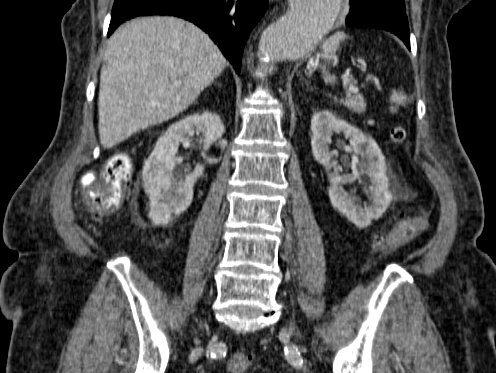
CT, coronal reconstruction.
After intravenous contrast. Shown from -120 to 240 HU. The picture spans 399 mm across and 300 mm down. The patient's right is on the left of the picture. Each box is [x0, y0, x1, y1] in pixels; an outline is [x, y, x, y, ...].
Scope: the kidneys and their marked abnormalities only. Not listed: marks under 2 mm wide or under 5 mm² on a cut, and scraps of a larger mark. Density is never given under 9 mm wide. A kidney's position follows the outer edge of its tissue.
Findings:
Right kidney [141, 110, 226, 230]. The left renal parenchyma is at [309, 108, 392, 231].
Focal abnormality of the right kidney, lower pole, 6 x 4 mm, at [169, 212, 178, 219].
Focal abnormality of the left kidney, at [308, 130, 315, 137]; smaller than 5 mm in this plane.
Focal abnormality of the left kidney, upper pole, at [318, 113, 328, 118].
Left renal focal abnormality, at [338, 191, 344, 197]; under 5 mm on this cut.
The left kidney has a focal abnormality of 8 x 6 mm, lateral part, at [359, 141, 370, 152].
Left renal focal abnormality, at [372, 156, 379, 161]; under 5 mm on this cut.
8 x 7 mm focal abnormality of the left kidney, lateral part, at [385, 167, 394, 178].